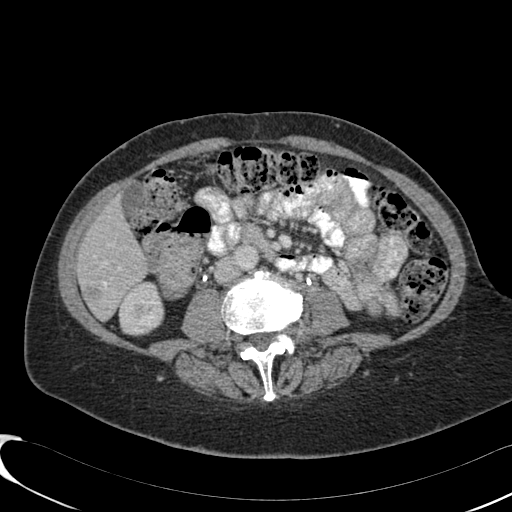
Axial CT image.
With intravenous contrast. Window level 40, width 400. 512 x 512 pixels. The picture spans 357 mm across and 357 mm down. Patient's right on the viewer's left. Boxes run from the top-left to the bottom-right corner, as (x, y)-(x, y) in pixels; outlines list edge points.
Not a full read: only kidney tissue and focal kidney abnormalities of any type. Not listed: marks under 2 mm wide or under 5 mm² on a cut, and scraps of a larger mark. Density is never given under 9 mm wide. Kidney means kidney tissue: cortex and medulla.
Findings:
Right kidney (117, 282)-(165, 336), cut through its lower third. Left kidney tissue: (366, 299)-(383, 319).
No focal lesion is recorded in either kidney on this cut.